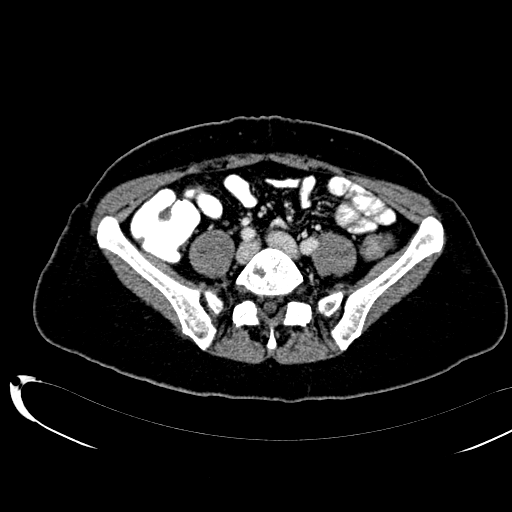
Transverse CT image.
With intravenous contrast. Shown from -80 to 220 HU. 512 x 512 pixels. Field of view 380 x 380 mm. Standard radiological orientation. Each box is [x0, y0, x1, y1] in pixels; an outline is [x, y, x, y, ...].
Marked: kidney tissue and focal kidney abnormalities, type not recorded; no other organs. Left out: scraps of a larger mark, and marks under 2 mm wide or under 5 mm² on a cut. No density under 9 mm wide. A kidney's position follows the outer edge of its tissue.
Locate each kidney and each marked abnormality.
This slice is about 5 cm below the level of the kidneys and shows no kidney.